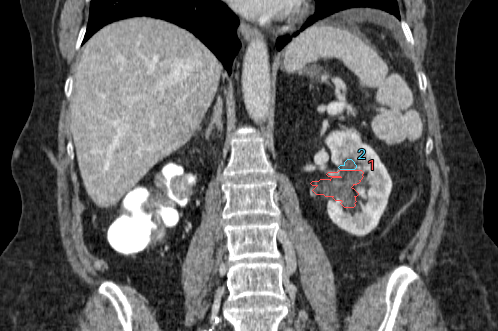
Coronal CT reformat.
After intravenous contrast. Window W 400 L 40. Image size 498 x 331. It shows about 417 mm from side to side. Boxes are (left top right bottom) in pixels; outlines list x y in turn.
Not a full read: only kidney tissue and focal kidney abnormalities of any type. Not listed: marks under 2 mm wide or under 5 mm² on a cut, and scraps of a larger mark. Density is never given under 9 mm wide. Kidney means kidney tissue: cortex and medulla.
The right renal fossa holds no kidney. Left kidney tissue: outline (345 129 350 129 356 132 363 142 367 143 375 151 375 153 379 156 381 162 385 165 392 179 392 190 388 198 386 209 381 216 379 223 375 229 367 236 352 236 349 233 340 229 332 222 329 217 329 214 327 213 328 200 334 200 342 206 344 211 347 211 352 215 359 213 362 210 363 206 367 203 367 197 370 189 370 185 367 181 368 173 363 170 360 163 352 161 350 158 347 159 341 165 335 165 332 161 330 148 327 145 327 138 331 133 343 131).
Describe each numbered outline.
1. Area marked in the left renal sinus, as with every area marked in the sinus, lesion and collecting system are not told apart; average density 10 HU, lower than the kidney tissue beside it (about 100 HU).
2. Area marked in the left renal sinus.